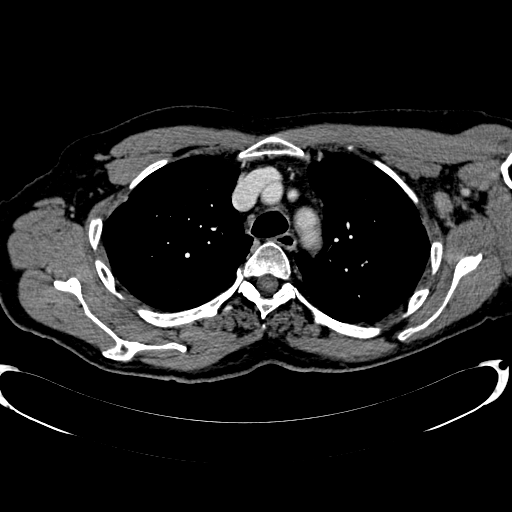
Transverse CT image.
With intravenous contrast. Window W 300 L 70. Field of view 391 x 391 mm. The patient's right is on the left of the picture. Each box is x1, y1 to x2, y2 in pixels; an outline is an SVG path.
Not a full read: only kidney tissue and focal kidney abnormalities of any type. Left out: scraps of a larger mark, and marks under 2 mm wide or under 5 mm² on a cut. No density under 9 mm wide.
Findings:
This slice is about 23 cm above the level of the kidneys and shows no kidney.